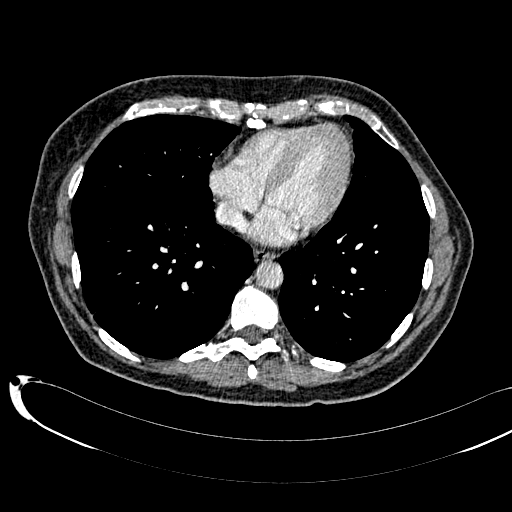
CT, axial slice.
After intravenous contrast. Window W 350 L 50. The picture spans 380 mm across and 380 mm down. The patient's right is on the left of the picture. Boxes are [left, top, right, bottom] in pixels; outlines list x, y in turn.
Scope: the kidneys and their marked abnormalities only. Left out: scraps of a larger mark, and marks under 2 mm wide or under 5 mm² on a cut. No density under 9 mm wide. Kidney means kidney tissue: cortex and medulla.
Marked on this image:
No kidney is on this slice, which lies roughly 7 cm above the level of the kidneys.